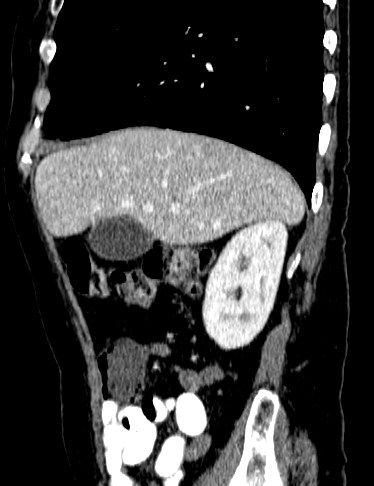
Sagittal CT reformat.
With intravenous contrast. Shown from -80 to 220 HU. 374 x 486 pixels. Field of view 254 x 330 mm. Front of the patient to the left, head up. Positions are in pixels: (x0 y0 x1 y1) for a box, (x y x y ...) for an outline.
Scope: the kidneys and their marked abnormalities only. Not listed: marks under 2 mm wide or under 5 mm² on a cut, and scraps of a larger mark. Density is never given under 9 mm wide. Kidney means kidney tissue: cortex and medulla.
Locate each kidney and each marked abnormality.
Right kidney tissue: (200 219 290 351).
No focal lesion is recorded in the right kidney on this cut.